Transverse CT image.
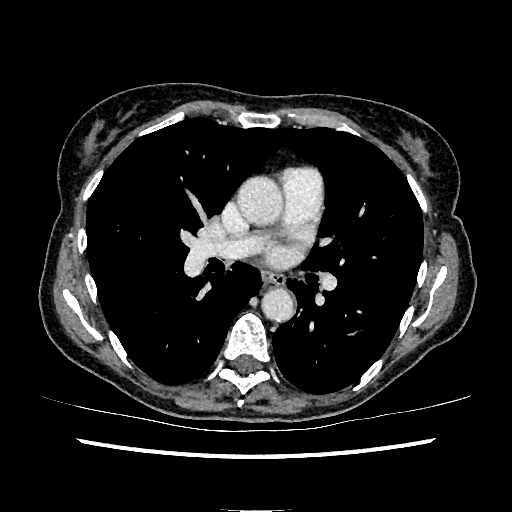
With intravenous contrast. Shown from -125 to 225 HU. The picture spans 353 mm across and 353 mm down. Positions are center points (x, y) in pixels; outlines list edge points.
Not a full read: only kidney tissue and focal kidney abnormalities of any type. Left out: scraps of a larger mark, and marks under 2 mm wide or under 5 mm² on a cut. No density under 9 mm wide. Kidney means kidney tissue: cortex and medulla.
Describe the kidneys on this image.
This slice is about 13 cm above the level of the kidneys and shows no kidney.